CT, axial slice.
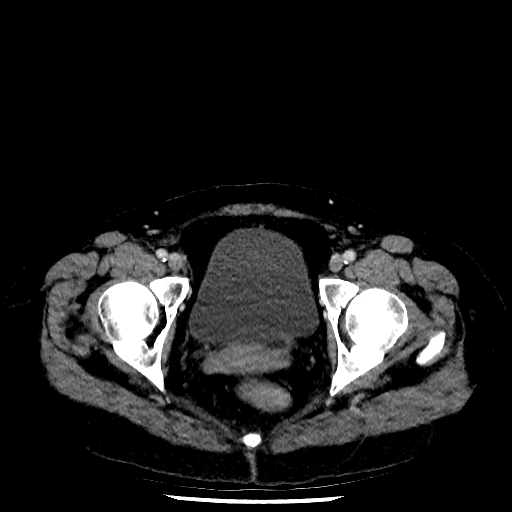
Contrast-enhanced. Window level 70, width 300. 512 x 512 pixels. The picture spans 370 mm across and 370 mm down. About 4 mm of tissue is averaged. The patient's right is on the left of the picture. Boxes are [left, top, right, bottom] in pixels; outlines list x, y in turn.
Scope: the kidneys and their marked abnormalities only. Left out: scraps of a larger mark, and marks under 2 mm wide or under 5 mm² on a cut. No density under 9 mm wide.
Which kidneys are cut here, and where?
This slice is roughly 14 cm below the level of the kidneys and shows no kidney.
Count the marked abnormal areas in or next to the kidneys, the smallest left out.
None.